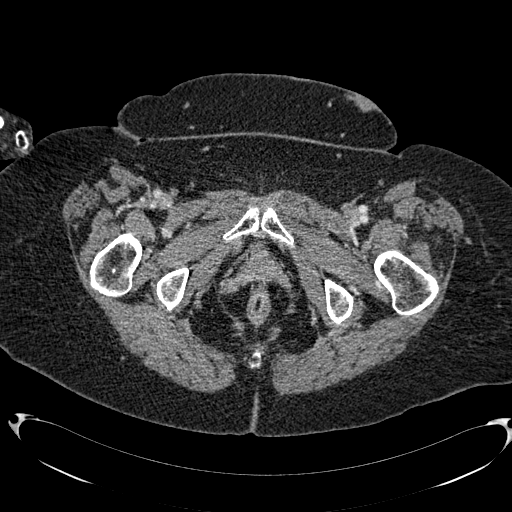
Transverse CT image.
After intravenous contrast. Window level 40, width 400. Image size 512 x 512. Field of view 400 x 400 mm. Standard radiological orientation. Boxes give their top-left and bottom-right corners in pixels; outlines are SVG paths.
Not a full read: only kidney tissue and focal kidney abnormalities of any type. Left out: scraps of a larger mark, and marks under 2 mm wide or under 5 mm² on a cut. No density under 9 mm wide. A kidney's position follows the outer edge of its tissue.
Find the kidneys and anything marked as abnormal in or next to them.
This slice is about 16 cm below the level of the kidneys and shows no kidney.